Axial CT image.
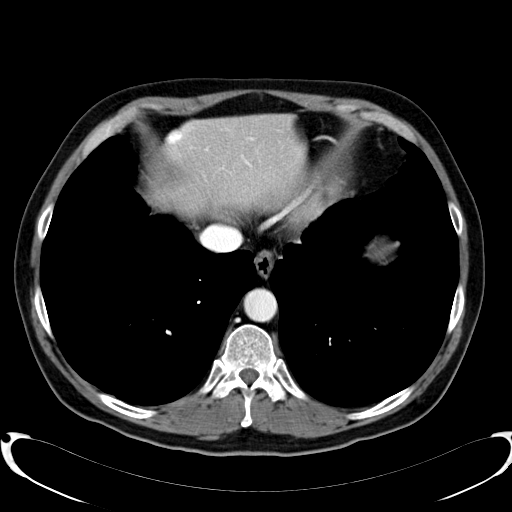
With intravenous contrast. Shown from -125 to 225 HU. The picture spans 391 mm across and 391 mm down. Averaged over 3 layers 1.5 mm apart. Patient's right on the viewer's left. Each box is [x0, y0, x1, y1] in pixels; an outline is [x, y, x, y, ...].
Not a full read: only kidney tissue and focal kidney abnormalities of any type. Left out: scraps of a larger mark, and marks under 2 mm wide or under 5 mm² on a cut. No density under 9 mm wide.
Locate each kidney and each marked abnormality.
No kidney is on this slice, which lies roughly 8 cm above the level of the kidney.